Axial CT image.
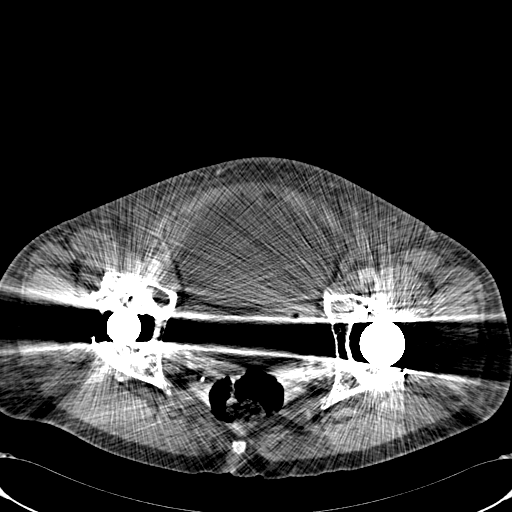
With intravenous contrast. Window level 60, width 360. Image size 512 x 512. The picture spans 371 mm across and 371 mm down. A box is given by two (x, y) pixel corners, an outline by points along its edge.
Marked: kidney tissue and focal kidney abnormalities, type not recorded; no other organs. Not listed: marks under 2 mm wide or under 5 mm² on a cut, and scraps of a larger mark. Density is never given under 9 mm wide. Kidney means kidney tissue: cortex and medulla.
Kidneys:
The slice lies below the level of the kidneys, by roughly 15 cm; no kidney tissue is cut.